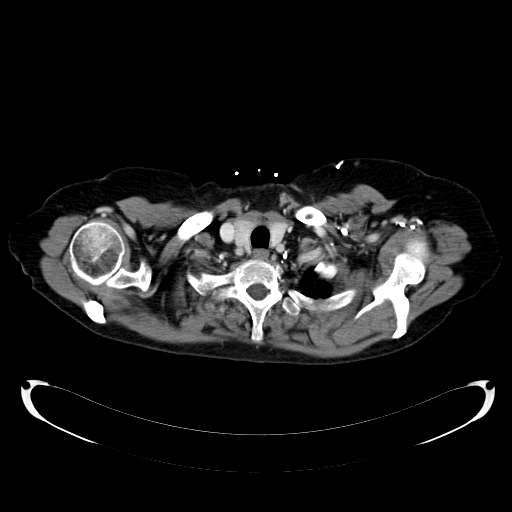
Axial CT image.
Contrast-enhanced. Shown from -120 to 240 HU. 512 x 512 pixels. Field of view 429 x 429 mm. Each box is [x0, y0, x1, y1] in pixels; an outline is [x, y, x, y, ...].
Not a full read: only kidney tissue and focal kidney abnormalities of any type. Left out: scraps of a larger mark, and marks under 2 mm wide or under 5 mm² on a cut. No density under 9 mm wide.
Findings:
The slice lies above the level of the kidney, by roughly 23 cm; no kidney tissue is cut.